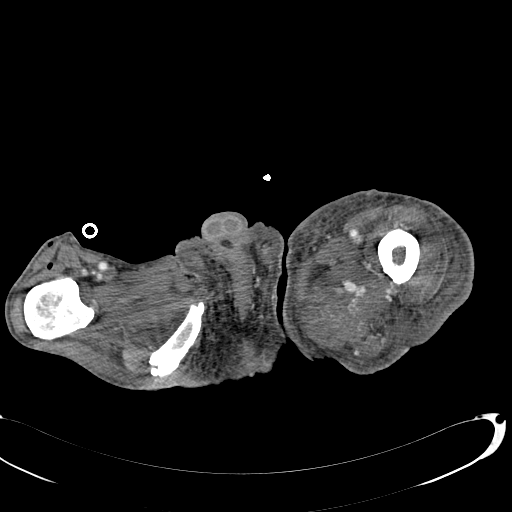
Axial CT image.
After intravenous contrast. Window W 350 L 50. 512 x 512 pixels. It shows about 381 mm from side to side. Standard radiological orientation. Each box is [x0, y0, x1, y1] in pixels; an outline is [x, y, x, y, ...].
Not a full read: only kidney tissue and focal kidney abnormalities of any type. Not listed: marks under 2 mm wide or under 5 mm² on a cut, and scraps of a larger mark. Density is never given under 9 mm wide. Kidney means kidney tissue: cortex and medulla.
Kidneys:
The slice lies below the level of the kidney, by about 19 cm; no kidney tissue is cut.